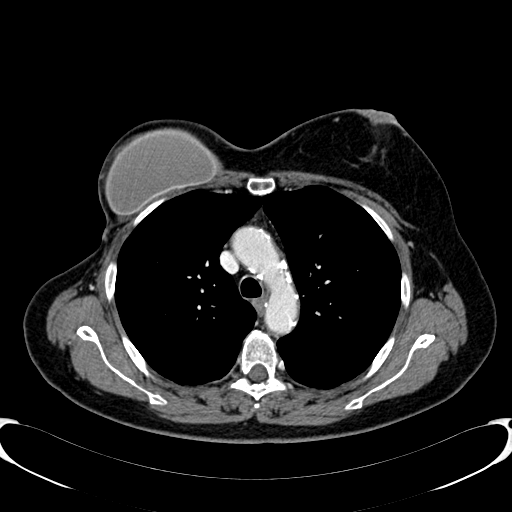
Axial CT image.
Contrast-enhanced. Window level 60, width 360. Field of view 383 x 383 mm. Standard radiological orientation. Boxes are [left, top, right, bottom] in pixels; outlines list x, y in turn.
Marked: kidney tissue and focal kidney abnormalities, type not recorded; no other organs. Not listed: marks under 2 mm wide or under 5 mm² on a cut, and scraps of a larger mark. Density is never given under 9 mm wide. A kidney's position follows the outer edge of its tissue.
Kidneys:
This slice is about 19 cm above the level of the kidneys and shows no kidney.